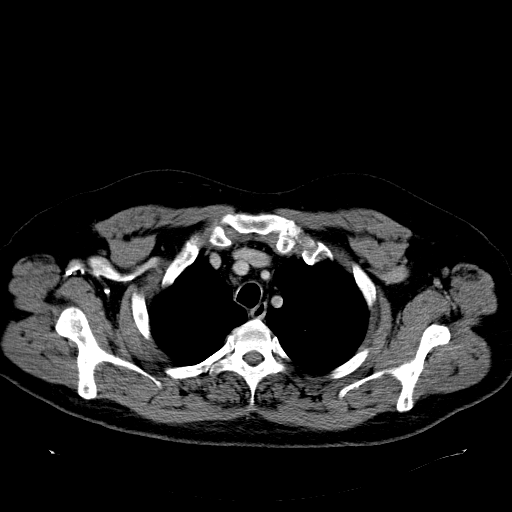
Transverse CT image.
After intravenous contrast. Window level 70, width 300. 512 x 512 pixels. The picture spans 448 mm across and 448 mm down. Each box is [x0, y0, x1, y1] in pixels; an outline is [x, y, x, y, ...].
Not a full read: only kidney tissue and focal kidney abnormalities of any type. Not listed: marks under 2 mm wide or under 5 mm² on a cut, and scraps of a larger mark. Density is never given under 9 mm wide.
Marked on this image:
No kidney is on this slice, which lies roughly 25 cm above the level of the kidneys.